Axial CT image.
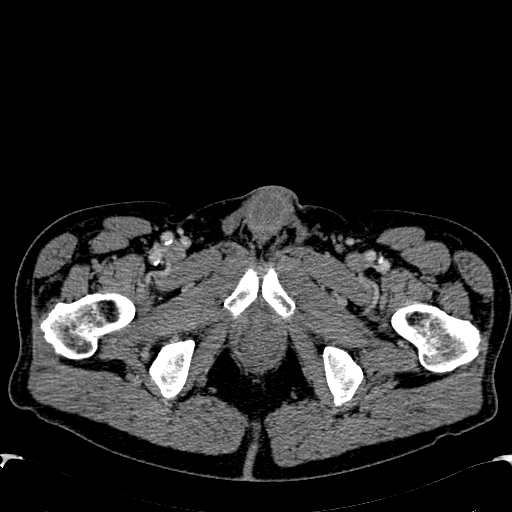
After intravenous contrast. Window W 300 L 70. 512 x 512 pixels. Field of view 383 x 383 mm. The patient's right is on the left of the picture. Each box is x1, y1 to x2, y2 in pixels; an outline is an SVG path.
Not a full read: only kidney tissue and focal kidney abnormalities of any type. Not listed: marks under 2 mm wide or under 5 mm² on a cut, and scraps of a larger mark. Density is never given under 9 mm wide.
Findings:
This slice is roughly 21 cm below the level of the kidneys and shows no kidney.